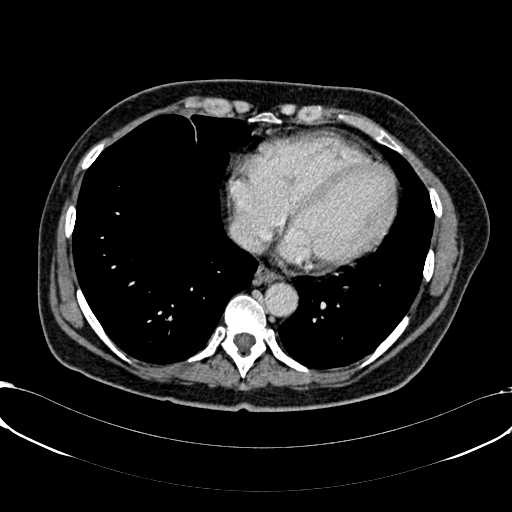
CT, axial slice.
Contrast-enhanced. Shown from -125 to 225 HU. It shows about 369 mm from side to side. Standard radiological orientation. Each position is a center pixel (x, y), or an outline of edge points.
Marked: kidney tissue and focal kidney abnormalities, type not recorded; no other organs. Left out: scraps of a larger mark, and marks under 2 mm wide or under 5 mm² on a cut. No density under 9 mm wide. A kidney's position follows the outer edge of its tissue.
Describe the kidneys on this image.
The slice lies above the level of the kidneys, by about 7 cm; no kidney tissue is cut.